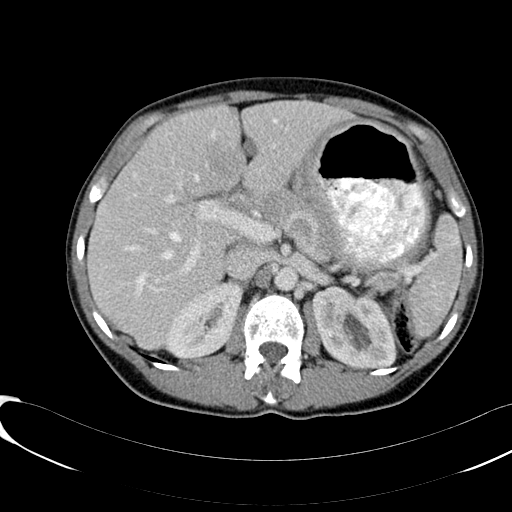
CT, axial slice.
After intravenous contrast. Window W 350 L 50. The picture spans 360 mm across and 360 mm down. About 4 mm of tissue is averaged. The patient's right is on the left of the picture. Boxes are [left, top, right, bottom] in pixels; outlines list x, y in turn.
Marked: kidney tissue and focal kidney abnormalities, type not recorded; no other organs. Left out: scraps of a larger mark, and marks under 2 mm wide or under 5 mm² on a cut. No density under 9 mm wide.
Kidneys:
The right renal parenchyma is at [166, 281, 244, 360]; the slice crosses its upper pole. Left kidney tissue: [311, 286, 398, 370].
No focal abnormality is marked in either kidney on this image.